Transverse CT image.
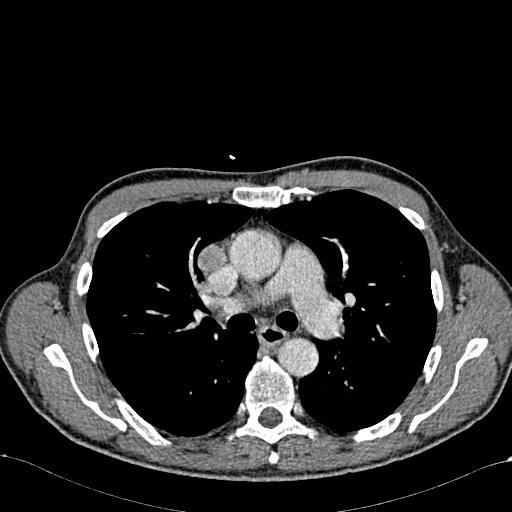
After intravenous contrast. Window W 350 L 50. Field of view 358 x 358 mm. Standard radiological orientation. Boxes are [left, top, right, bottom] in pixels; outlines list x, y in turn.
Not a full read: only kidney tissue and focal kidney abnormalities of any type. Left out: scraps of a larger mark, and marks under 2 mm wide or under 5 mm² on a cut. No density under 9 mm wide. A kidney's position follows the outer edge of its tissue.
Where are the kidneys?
The slice lies above the level of the kidney, by about 17 cm; no kidney tissue is cut.
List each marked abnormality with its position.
None.